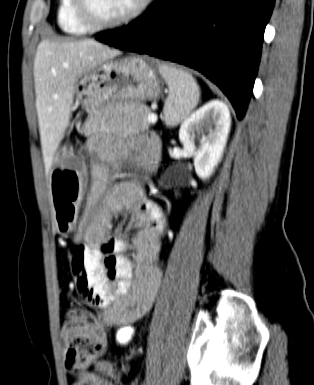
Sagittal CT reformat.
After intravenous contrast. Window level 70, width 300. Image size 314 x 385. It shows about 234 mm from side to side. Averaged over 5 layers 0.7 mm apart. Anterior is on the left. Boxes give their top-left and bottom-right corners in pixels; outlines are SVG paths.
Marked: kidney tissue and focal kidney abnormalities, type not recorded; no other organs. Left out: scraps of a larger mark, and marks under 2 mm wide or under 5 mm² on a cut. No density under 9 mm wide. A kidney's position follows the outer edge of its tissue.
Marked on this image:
Left kidney x1=177 y1=97 x2=232 y2=182.
The left kidney shows no marked abnormality here.